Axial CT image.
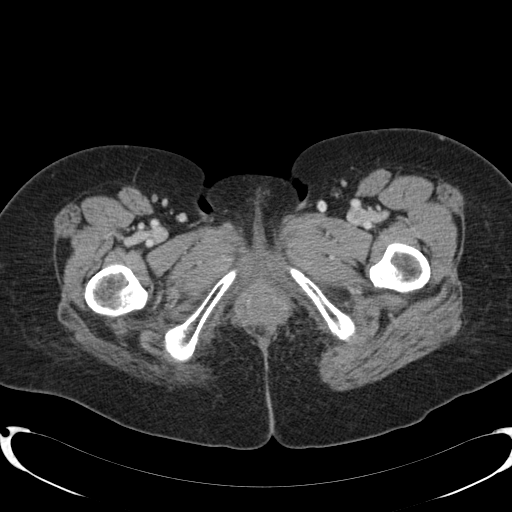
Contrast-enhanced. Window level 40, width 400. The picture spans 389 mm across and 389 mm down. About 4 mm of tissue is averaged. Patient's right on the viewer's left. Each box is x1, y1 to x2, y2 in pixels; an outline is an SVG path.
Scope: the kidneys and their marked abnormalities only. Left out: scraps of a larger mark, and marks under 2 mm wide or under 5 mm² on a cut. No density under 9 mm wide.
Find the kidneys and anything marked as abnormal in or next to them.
The slice lies below the level of the kidneys, by about 23 cm; no kidney tissue is cut.